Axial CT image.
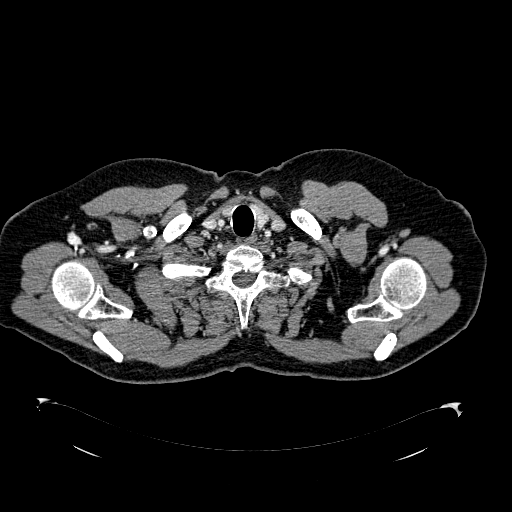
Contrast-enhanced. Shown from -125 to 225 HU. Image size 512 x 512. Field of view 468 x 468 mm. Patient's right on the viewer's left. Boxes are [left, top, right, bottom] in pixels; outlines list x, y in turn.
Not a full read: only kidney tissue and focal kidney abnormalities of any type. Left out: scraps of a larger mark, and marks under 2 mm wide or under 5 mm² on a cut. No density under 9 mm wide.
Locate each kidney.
This slice is roughly 27 cm above the level of the kidneys and shows no kidney.
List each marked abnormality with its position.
None.